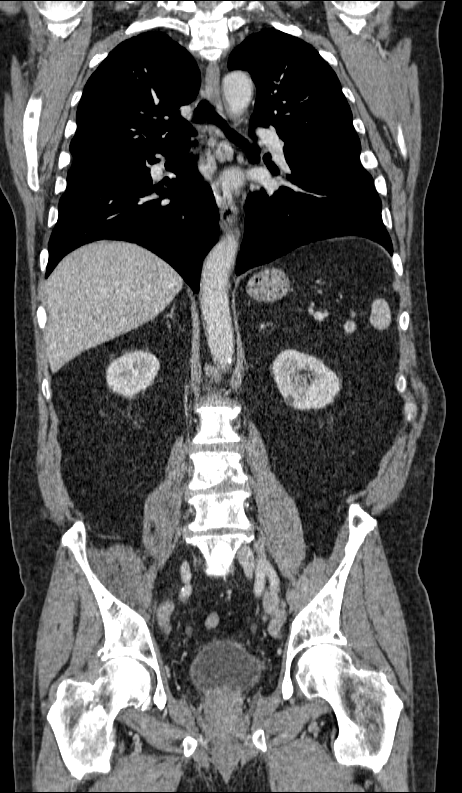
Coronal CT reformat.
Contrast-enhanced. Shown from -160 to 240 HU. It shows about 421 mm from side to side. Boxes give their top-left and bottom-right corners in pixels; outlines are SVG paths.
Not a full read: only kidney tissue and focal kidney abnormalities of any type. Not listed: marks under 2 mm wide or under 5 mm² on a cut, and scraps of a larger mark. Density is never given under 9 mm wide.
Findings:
Right kidney tissue: outline M124 351H149L156 356L160 361L159 372L154 378V381L146 389L132 396H126L124 394H118L116 392L111 391L106 382V374L111 361L118 358Z. Left kidney tissue: outline M284 349H296L303 353L314 356L322 361L338 376L340 387L333 398L331 404H327L323 407V409L304 410L295 409L290 406L294 401V399L291 396H289L286 400L284 399L281 390L276 385L275 374L273 371V364L277 356Z.
Lesion of the left kidney, medial part, 8 x 7 mm, at x1=284 y1=395 x2=295 y2=405.